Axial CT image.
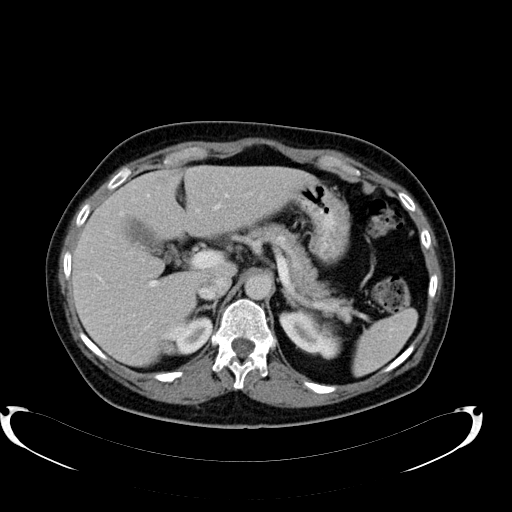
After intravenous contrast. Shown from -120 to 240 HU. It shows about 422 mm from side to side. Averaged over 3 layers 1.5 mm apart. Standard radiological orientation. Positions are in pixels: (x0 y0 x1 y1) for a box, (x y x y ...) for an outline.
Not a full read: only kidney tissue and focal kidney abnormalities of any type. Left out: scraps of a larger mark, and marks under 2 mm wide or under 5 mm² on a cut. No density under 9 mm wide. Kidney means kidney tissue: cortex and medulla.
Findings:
The right renal parenchyma is at (167 316 214 355); the slice crosses its upper pole. The left renal parenchyma is at (278 309 342 360), cut through its upper pole.
No focal abnormality is marked in either kidney on this image.